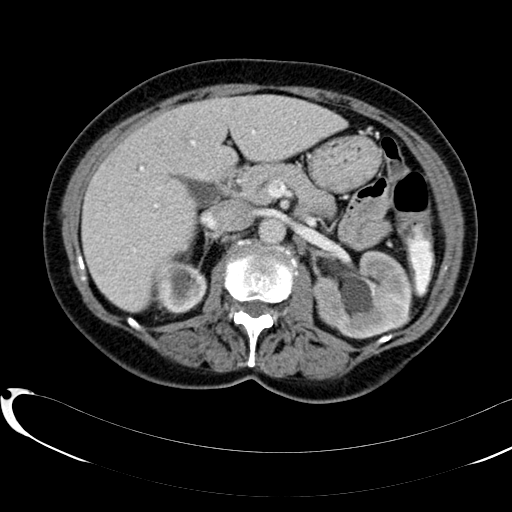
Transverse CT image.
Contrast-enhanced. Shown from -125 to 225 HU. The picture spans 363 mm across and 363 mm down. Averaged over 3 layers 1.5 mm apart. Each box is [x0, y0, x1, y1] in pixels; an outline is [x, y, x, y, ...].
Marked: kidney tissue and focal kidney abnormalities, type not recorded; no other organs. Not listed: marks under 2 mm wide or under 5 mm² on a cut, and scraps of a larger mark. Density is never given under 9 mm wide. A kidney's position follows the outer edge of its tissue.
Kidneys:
The right renal parenchyma is at [157, 261, 209, 315]. The left renal parenchyma is at [313, 249, 413, 341].
No lesion is recorded in either kidney on this cut.